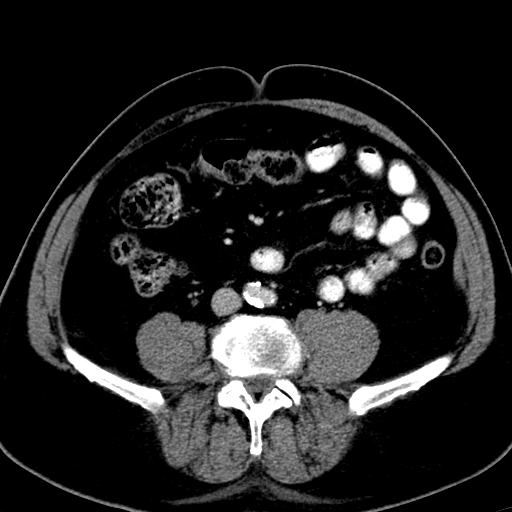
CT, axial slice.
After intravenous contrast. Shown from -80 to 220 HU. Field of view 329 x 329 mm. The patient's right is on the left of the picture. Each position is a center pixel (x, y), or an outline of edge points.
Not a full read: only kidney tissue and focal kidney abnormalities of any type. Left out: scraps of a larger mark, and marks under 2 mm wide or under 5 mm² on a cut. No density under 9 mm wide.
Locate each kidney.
No kidney is on this slice, which lies less than 3 cm below the level of the kidneys.
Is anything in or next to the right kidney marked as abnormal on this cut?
No.
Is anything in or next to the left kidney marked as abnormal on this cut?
No.